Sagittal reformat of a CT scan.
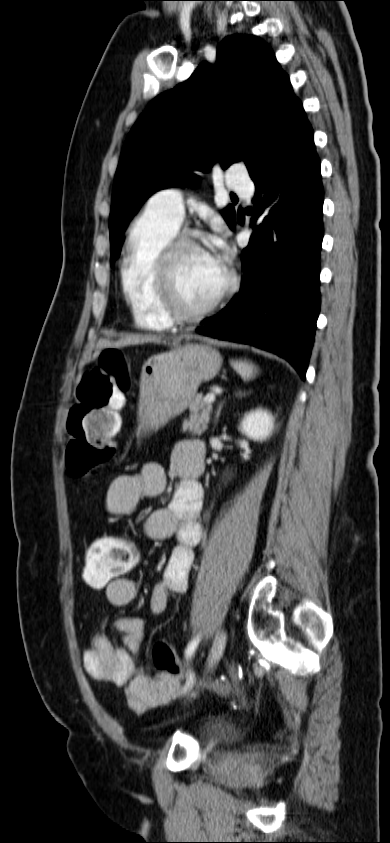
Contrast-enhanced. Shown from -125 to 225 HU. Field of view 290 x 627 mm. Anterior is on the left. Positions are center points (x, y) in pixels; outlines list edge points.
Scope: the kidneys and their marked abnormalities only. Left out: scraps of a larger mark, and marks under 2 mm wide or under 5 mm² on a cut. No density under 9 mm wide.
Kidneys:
Left kidney tissue: outline (256, 409) (263, 409) (268, 411) (273, 417) (272, 431) (267, 438) (262, 440) (249, 438) (242, 433) (241, 431) (241, 422) (246, 414).
The left kidney shows no marked focal lesion here.